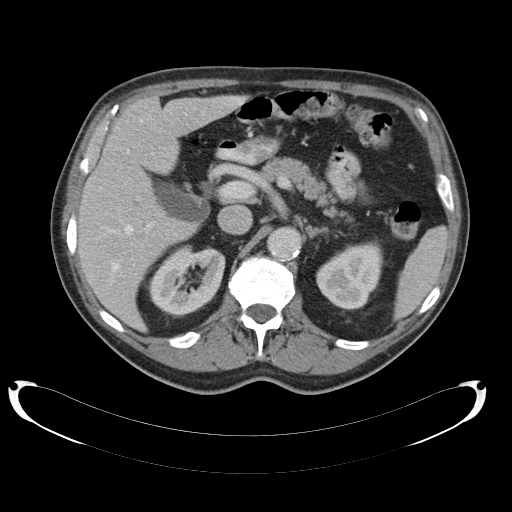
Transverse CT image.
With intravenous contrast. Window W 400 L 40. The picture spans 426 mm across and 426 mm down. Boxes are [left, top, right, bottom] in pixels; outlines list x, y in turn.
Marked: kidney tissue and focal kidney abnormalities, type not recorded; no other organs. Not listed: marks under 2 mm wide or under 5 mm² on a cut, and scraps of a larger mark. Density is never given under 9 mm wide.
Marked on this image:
The right renal parenchyma is at [148, 243, 227, 317]. The left renal parenchyma is at [315, 241, 384, 311].
No focal abnormality is marked in either kidney on this image.